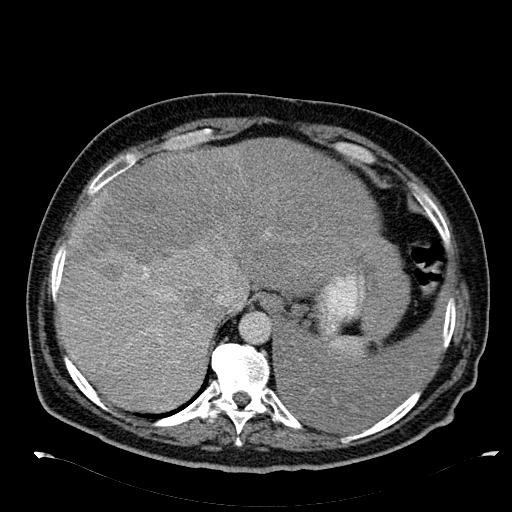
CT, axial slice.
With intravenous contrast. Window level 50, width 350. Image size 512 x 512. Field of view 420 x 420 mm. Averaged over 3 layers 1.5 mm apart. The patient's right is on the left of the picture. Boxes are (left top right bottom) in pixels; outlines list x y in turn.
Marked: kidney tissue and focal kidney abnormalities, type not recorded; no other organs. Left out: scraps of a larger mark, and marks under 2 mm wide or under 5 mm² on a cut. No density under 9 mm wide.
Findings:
This slice is about 5 cm above the level of the kidneys and shows no kidney.